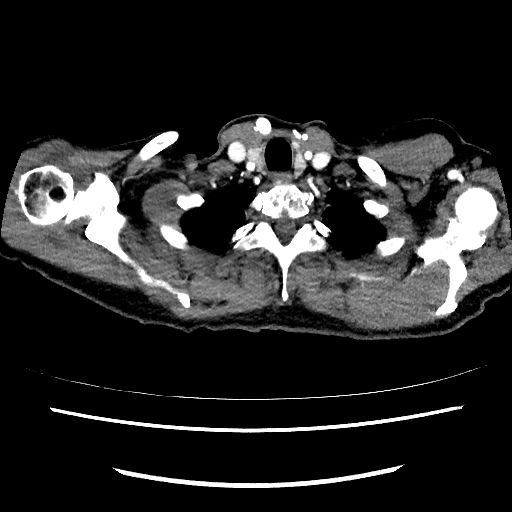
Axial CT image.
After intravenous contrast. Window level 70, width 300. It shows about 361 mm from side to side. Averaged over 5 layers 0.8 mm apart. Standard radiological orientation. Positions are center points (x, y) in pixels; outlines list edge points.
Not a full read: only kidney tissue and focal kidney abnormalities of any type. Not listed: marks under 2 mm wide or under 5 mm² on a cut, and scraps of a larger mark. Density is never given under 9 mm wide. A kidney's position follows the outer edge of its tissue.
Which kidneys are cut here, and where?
No kidney is on this slice, which lies roughly 22 cm above the level of the kidneys.
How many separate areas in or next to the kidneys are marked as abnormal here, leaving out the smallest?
None.